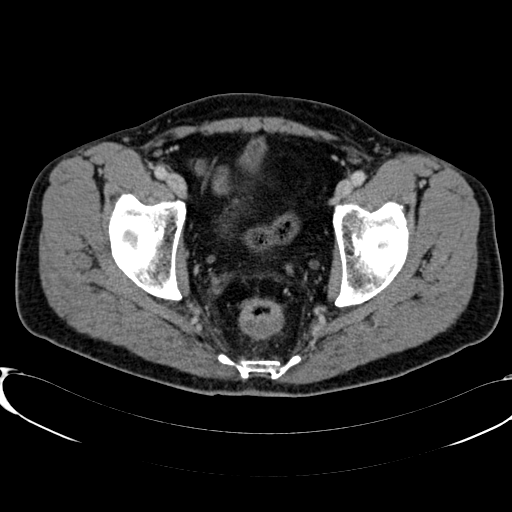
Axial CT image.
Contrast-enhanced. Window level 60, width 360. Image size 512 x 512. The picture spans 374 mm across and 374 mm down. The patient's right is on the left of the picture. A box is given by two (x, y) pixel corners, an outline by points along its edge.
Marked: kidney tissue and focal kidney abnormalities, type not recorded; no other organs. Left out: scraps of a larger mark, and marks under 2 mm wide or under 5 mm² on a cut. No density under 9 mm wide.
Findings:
This slice is about 17 cm below the level of the kidneys and shows no kidney.